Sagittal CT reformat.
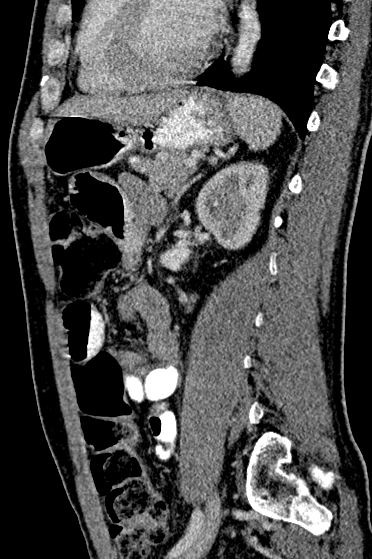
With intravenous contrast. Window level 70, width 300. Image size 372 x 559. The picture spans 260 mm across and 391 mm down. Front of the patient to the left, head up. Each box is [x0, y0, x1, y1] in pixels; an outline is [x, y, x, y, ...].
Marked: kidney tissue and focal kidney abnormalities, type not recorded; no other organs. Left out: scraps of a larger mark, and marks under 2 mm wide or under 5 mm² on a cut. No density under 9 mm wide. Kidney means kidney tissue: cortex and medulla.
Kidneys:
Left kidney tissue: outline [239, 161, 255, 162, 257, 164, 262, 164, 266, 166, 268, 169, 268, 191, 266, 193, 265, 205, 260, 211, 258, 226, 255, 230, 255, 234, 252, 237, 252, 239, 247, 245, 242, 248, 229, 251, 217, 244, 213, 235, 207, 231, 197, 218, 196, 199, 200, 190, 212, 176, 226, 166, 234, 164].
The left kidney shows no marked focal abnormality here.